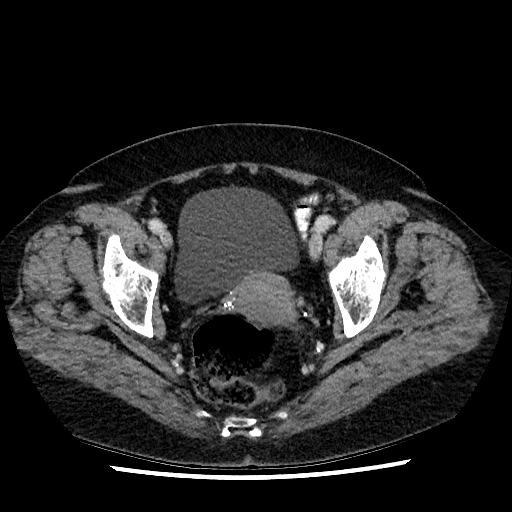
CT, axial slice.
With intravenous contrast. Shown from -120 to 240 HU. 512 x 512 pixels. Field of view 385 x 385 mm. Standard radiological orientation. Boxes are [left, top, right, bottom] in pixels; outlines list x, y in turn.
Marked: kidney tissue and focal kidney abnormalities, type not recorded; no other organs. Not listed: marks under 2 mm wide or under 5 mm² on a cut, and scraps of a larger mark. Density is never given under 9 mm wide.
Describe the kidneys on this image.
No kidney is on this slice, which lies about 15 cm below the level of the kidneys.